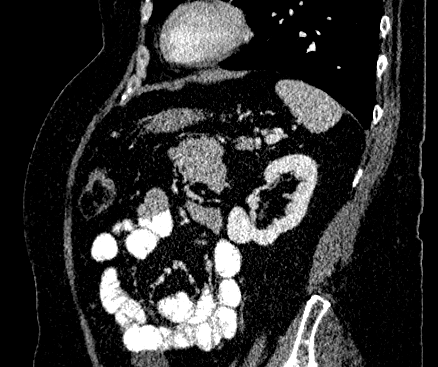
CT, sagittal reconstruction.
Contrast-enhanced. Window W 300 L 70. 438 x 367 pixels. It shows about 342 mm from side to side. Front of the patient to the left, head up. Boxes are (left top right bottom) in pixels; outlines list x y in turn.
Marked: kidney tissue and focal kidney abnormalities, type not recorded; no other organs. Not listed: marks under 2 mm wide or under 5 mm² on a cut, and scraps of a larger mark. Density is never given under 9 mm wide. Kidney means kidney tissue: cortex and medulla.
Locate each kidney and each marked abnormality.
Left kidney (225 151 318 247).